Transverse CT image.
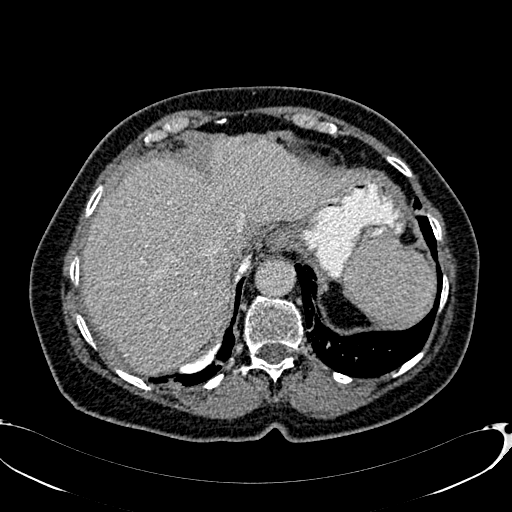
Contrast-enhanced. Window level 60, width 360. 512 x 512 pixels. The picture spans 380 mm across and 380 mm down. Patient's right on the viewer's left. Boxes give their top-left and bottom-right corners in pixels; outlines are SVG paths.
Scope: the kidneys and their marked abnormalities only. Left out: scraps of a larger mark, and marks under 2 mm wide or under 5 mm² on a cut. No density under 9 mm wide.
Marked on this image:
The slice lies above the level of the kidneys, by roughly 4 cm; no kidney tissue is cut.